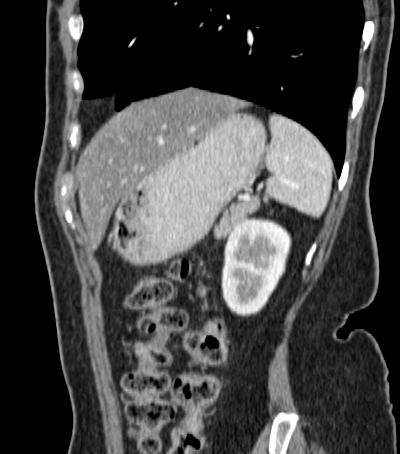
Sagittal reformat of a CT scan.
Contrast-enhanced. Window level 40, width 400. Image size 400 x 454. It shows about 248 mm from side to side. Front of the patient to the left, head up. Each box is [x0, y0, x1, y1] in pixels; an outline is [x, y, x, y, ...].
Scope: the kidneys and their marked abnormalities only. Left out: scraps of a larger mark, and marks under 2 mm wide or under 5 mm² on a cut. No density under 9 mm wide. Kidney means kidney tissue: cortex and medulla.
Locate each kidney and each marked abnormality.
Left kidney tissue: outline [245, 220, 269, 220, 270, 222, 279, 225, 288, 234, 290, 239, 290, 251, 289, 256, 284, 264, 285, 270, 279, 277, 280, 279, 274, 288, 273, 292, 269, 296, 267, 304, 255, 314, 235, 314, 230, 311, 226, 304, 221, 287, 221, 283, 223, 281, 223, 268, 225, 262, 224, 254, 226, 252, 225, 246, 227, 243, 227, 239, 231, 232, 237, 225, 244, 222].
No focal lesion is recorded in the left kidney on this cut.